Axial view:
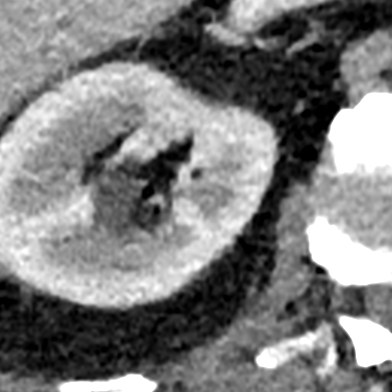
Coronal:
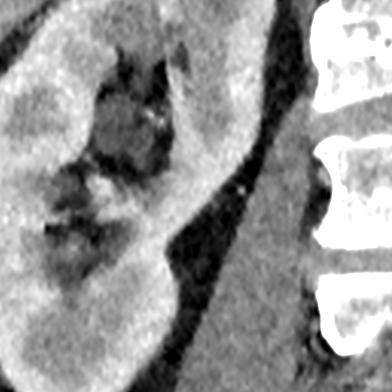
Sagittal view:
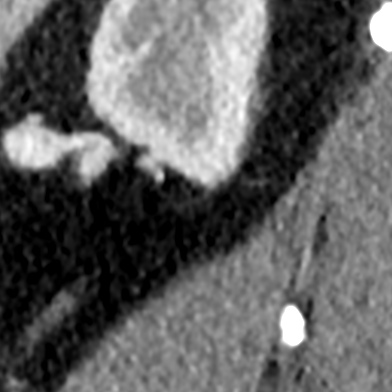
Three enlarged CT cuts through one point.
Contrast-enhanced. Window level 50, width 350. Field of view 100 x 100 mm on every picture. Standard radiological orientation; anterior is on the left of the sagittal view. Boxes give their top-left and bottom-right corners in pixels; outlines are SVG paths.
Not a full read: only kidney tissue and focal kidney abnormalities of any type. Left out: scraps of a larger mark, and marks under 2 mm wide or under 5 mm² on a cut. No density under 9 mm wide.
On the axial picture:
Right kidney x1=0 y1=60 x2=283 y2=312.
No focal abnormality is marked in the right kidney on this image.
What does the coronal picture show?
Right kidney x1=0 y1=0 x2=279 y2=391 (cut off by the picture's edge).
The right kidney shows no marked abnormality here.
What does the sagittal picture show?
Right kidney x1=84 y1=0 x2=274 y2=191 (partly outside the picture).
No abnormality is recorded in the right kidney on this cut.